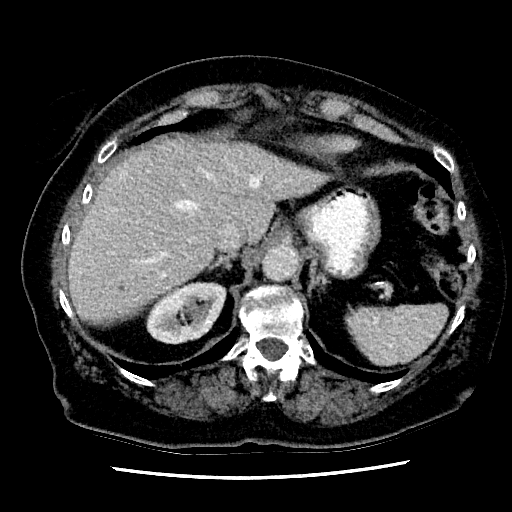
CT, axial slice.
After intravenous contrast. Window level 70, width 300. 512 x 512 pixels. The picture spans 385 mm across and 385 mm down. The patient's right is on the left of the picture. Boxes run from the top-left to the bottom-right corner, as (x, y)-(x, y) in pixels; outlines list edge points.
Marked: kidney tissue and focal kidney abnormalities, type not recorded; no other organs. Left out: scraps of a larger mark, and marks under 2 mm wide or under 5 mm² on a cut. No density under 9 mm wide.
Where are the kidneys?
Right kidney tissue: outline (193, 283) (217, 283) (223, 286) (226, 290) (224, 306) (213, 326) (202, 337) (195, 340) (188, 340) (179, 344) (166, 344) (153, 338) (147, 330) (147, 321) (149, 314) (154, 306) (175, 290), cut through its upper third. The left kidney ends at about this level.
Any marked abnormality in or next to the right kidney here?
No. No lesion is recorded in the right kidney on this cut.
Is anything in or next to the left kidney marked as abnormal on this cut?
No.